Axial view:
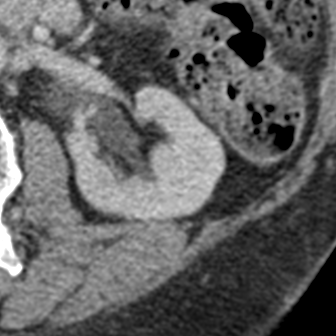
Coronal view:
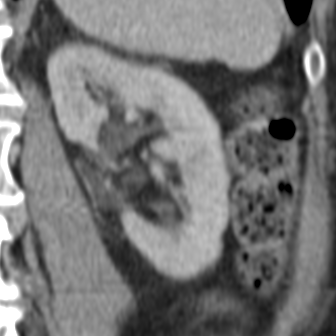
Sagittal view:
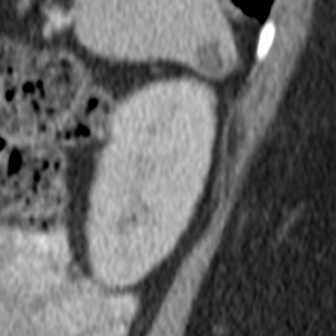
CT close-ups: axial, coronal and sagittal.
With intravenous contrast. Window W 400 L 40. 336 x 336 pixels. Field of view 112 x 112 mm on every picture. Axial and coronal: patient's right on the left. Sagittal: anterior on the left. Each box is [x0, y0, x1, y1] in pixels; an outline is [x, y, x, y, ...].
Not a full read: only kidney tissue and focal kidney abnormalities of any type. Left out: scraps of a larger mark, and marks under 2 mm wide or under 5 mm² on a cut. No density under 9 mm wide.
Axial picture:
The left renal parenchyma is at [62, 81, 228, 225], cut through its middle third.
No abnormality is recorded in the left kidney on this cut.
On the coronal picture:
The left renal parenchyma is at [44, 39, 234, 285].
The left kidney shows no marked abnormality here.
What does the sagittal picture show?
The left renal parenchyma is at [82, 74, 219, 294].
No abnormality is recorded in the left kidney on this cut.